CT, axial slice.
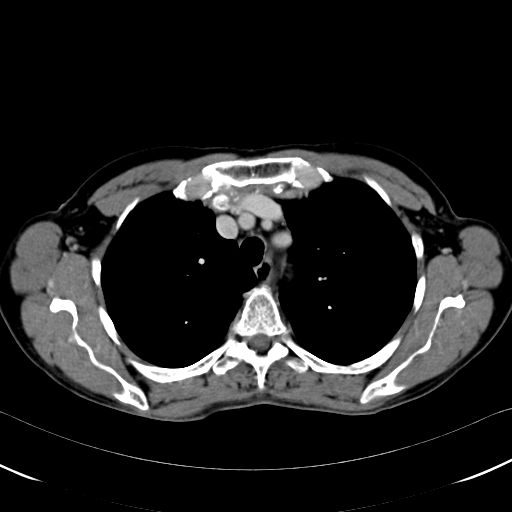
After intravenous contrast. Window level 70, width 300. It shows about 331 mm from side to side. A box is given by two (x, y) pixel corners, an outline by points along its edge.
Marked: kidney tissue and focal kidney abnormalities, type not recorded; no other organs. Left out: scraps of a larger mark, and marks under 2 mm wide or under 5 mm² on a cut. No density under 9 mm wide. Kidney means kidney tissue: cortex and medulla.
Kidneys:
The slice lies above the level of the kidneys, by about 19 cm; no kidney tissue is cut.